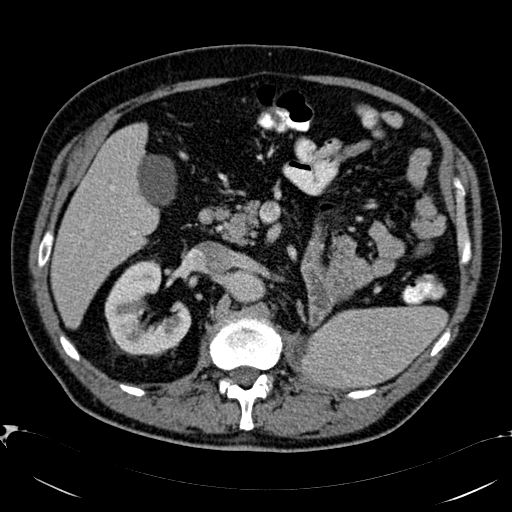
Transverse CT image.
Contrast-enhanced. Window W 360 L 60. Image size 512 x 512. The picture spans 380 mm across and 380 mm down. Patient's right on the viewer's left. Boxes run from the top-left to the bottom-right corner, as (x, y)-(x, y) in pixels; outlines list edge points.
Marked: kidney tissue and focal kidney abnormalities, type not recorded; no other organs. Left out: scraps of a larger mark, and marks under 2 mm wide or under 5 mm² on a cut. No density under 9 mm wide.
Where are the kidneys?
Right kidney tissue: outline (141, 261) (152, 261) (153, 263) (159, 265) (160, 283) (158, 288) (154, 292) (149, 292) (144, 297) (143, 313) (137, 319) (141, 328) (147, 330) (151, 327) (159, 325) (166, 319) (173, 317) (177, 313) (177, 312) (173, 310) (174, 305) (177, 303) (185, 306) (189, 310) (191, 318) (189, 330) (186, 332) (185, 337) (179, 342) (179, 344) (174, 348) (165, 350) (160, 354) (137, 354) (125, 352) (121, 349) (117, 345) (115, 339) (110, 334) (109, 322) (106, 318) (105, 313) (106, 300) (108, 299) (110, 291) (112, 290) (117, 280) (128, 268) (130, 268) (132, 265) (140, 263); the slice crosses its middle third. The left kidney is absent.
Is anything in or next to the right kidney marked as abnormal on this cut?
No. The right kidney shows no marked abnormality here.
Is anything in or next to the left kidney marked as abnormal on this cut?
No.